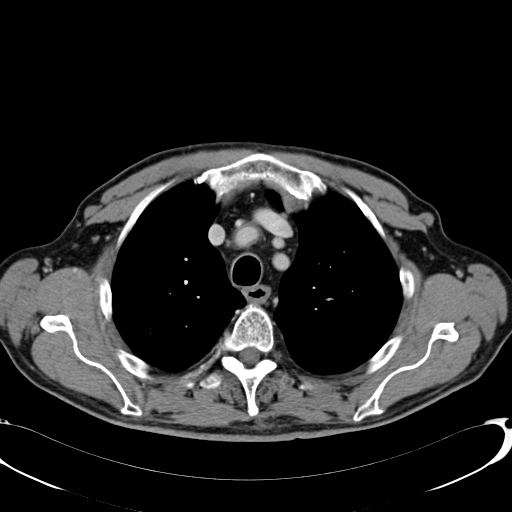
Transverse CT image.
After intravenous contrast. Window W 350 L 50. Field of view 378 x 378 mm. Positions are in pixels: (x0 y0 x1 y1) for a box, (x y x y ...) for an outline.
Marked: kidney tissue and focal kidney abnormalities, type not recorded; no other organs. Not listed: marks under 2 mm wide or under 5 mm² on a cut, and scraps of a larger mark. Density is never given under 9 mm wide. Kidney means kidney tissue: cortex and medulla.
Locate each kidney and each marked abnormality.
The slice lies above the level of the kidneys, by roughly 25 cm; no kidney tissue is cut.